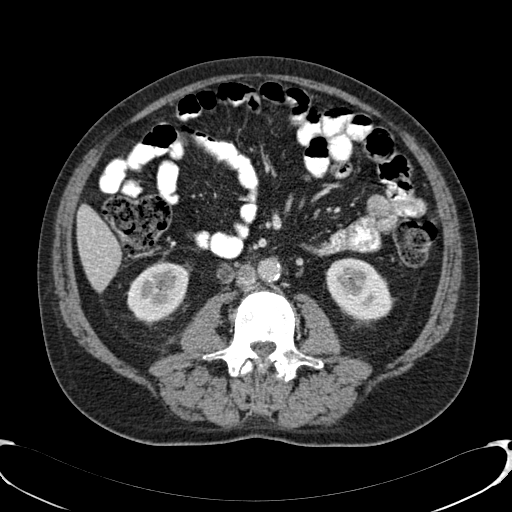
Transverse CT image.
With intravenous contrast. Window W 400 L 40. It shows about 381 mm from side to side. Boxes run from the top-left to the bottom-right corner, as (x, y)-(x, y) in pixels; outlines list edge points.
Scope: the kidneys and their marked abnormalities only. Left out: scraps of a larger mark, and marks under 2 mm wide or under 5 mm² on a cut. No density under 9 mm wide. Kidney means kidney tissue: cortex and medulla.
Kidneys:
The right renal parenchyma is at (126, 260)-(190, 326), cut through its lower pole. Left kidney (325, 256)-(394, 323), cut through its lower pole.
No focal abnormality is recorded in either kidney on this cut.